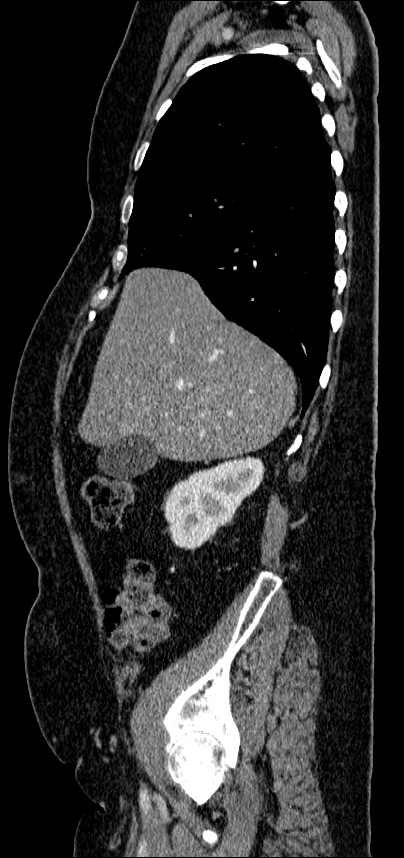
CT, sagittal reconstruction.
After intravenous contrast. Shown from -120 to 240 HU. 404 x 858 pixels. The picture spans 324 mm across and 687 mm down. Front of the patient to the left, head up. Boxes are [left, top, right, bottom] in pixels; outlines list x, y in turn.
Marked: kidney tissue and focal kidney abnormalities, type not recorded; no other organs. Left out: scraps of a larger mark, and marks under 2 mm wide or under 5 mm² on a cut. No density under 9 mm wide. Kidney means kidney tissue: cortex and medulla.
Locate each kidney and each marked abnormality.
Right kidney [164, 457, 266, 549].
No focal abnormality is marked in the right kidney on this image.